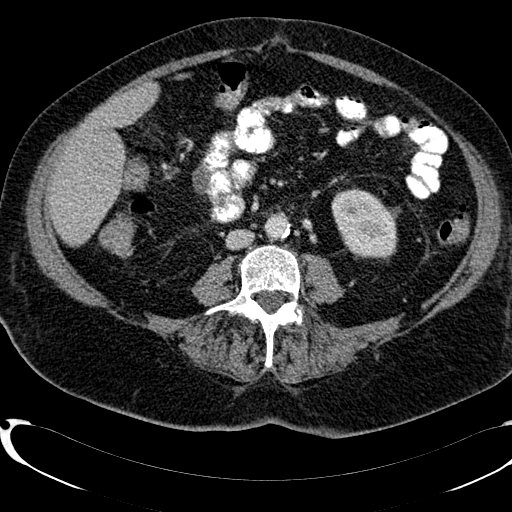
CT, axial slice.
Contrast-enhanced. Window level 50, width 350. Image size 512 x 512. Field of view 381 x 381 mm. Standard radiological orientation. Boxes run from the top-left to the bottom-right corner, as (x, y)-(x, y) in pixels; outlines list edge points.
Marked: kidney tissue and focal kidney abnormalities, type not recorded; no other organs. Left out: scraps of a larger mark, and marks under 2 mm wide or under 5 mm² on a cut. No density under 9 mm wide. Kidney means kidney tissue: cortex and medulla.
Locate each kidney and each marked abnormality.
No right kidney on this image. The left renal parenchyma is at (330, 187)-(400, 261).
No lesion is recorded in the left kidney on this cut.